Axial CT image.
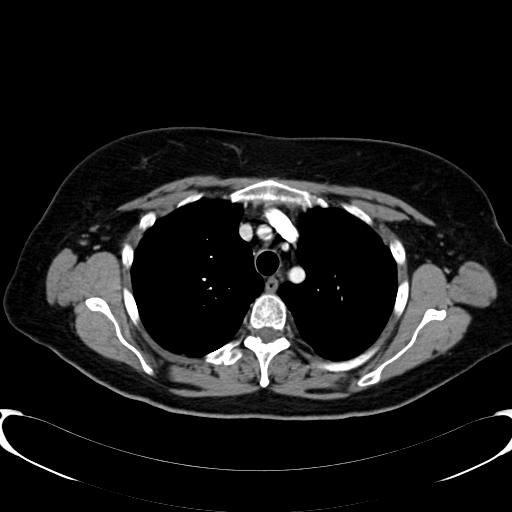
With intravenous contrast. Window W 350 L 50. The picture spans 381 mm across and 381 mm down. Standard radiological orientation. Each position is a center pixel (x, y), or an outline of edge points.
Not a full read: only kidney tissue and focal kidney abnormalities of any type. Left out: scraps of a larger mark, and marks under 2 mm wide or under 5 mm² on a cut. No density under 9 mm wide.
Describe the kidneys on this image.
This slice is about 23 cm above the level of the kidneys and shows no kidney.